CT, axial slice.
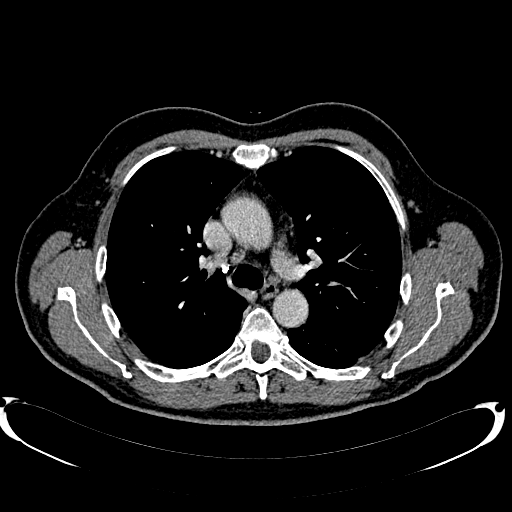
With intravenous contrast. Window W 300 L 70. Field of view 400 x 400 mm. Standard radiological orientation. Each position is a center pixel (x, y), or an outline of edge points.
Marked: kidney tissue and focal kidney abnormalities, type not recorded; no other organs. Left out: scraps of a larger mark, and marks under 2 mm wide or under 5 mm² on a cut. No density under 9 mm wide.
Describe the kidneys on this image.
The slice lies above the level of the kidneys, by about 15 cm; no kidney tissue is cut.